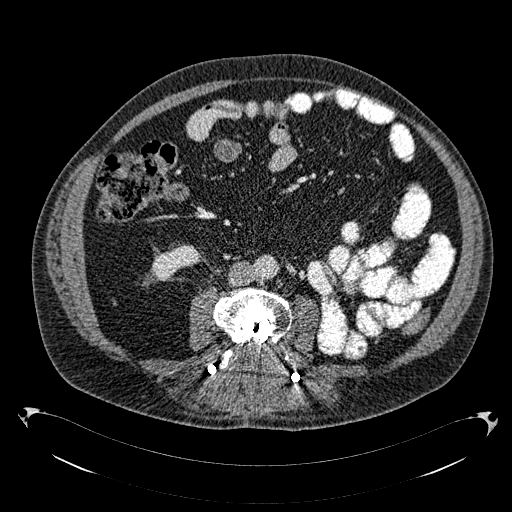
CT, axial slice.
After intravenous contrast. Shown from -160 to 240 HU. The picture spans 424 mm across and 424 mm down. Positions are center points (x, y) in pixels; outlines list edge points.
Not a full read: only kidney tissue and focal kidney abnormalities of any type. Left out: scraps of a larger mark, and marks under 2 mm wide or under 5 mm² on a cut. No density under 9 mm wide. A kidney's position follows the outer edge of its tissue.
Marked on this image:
Right kidney tissue: outline (184, 246) (190, 246) (195, 248) (200, 254) (199, 259) (192, 265) (178, 269) (168, 278) (159, 277) (153, 269) (155, 259) (162, 254) (166, 254); the slice crosses its lower pole. The left kidney is not seen on this cut.
No focal abnormality is marked in the right kidney on this image.